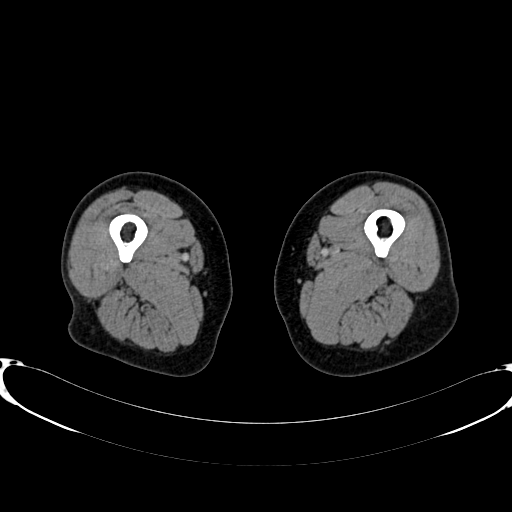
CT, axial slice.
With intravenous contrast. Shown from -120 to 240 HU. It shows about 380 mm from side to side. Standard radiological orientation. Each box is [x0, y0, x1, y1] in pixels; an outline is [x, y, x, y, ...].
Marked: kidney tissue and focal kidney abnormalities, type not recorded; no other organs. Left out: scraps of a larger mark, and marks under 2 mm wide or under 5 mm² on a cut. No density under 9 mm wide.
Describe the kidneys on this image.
The slice lies below the level of the kidneys, by about 36 cm; no kidney tissue is cut.